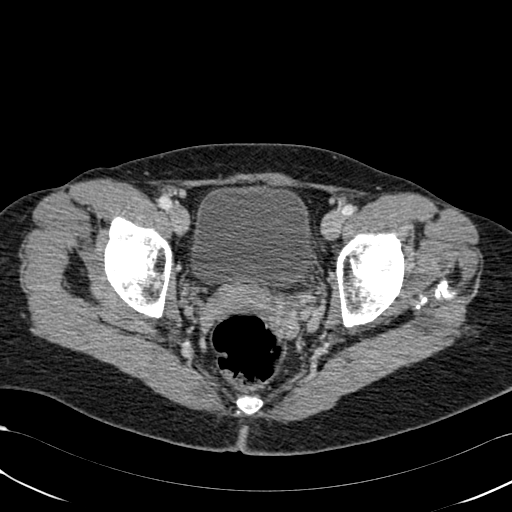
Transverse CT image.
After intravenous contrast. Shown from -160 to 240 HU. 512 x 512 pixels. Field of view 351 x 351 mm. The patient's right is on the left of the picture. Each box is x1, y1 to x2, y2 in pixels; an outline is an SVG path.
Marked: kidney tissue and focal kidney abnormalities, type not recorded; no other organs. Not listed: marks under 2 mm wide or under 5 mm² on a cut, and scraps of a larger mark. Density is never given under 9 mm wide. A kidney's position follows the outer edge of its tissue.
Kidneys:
This slice is roughly 15 cm below the level of the kidneys and shows no kidney.